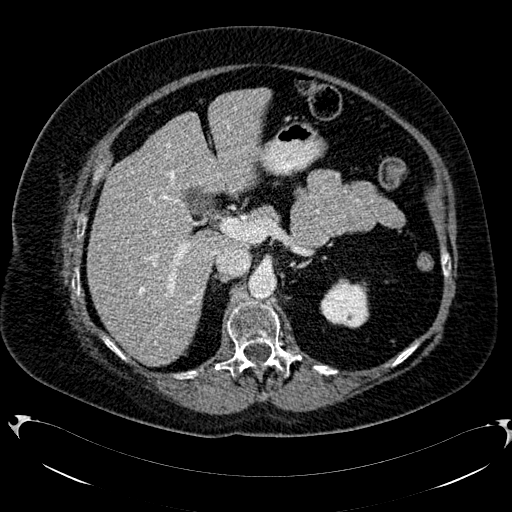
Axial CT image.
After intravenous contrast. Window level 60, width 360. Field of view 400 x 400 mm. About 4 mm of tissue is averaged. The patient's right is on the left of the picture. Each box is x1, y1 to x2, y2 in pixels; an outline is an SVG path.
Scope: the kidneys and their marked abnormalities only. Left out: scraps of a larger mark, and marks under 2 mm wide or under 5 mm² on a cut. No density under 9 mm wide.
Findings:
The right kidney is not seen on this cut. Left kidney tissue: x1=319 y1=278 x2=371 y2=330, at the level of its upper pole.
The left kidney has a focal abnormality of 0.5 x 0.4 cm, posterior part, at x1=346 y1=313 x2=353 y2=322.